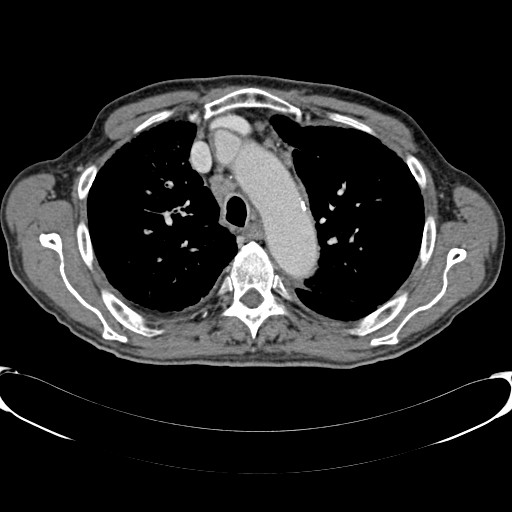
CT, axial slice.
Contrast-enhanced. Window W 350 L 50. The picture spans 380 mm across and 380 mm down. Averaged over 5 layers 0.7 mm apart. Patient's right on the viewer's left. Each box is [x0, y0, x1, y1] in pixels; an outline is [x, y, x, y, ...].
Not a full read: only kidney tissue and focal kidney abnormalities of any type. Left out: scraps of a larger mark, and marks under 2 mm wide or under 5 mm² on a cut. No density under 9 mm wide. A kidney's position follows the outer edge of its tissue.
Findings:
The slice lies above the level of the kidneys, by about 19 cm; no kidney tissue is cut.